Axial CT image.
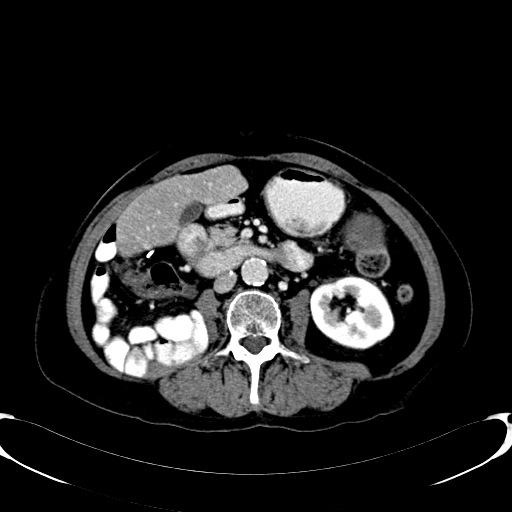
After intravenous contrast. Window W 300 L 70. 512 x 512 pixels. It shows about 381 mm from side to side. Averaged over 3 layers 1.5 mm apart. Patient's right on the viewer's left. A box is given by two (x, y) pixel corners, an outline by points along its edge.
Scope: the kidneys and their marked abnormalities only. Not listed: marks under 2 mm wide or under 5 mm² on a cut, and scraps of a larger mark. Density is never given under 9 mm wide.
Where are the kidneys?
There is no right kidney. Left kidney tissue: (309, 275)-(396, 350).
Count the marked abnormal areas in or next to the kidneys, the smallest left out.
None.
The left kidney shows no marked abnormality here.